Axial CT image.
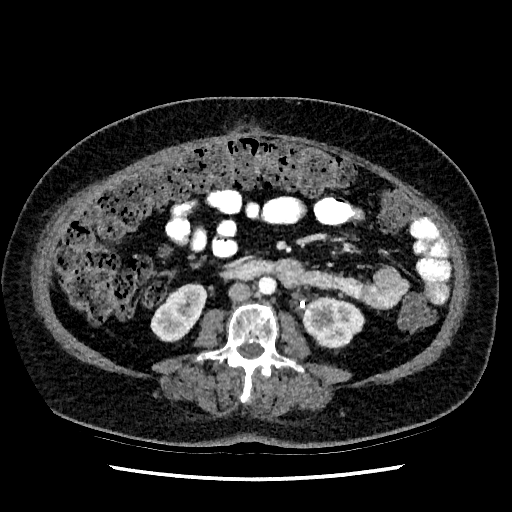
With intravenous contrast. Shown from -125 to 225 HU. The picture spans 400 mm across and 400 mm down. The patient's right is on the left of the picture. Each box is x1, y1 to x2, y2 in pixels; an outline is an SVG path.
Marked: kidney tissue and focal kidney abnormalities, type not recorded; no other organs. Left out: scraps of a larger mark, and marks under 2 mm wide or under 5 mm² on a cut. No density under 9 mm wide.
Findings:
Right kidney tissue: x1=149 y1=282 x2=209 y2=344; the slice crosses its lower third. The left renal parenchyma is at x1=301 y1=295 x2=367 y2=350; the slice crosses its lower third.
No lesion is recorded in either kidney on this cut.